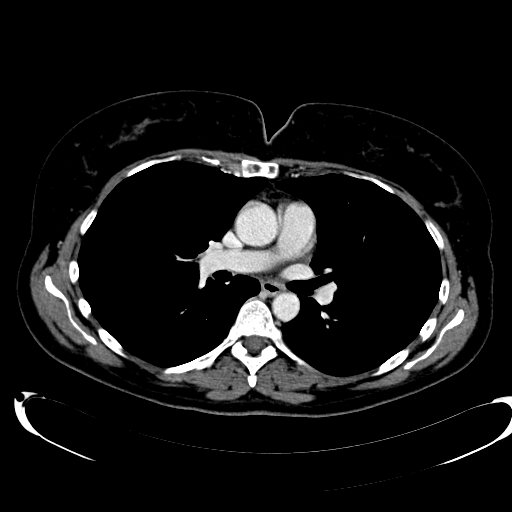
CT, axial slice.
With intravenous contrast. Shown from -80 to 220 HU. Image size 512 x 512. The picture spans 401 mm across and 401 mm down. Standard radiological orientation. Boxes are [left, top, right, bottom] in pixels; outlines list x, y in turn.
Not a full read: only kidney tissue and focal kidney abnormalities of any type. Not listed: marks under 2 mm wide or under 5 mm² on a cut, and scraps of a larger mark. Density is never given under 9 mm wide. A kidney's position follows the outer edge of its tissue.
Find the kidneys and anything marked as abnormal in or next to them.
This slice is roughly 15 cm above the level of the kidneys and shows no kidney.